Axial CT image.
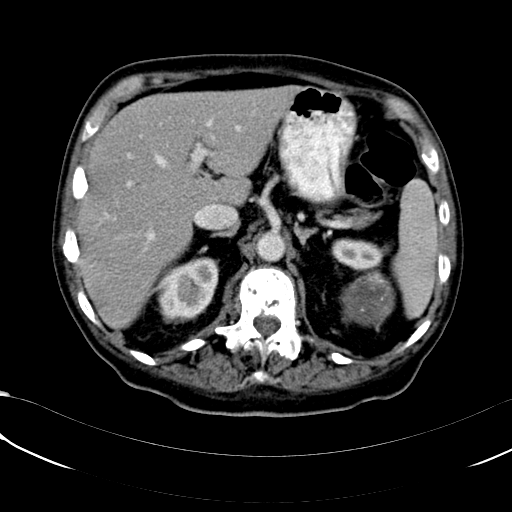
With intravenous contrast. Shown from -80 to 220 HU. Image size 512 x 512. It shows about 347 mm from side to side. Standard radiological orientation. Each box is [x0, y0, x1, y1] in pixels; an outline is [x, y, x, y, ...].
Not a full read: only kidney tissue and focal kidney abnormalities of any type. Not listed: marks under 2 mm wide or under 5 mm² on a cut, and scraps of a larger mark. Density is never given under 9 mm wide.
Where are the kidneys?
Right kidney [157, 256, 220, 319], cut through its upper pole. Left kidney [332, 239, 383, 275].
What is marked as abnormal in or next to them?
- Focal abnormality of the left kidney, 37 mm, outline [368, 273, 378, 273, 390, 285, 394, 296, 394, 307, 392, 312, 385, 320, 374, 325, 367, 325, 357, 321, 348, 320, 344, 313, 345, 305, 341, 299, 350, 284, 354, 283]; average density 40 HU, darker than the nearby kidney tissue (about 135 HU).
No focal abnormality is recorded in the right kidney on this cut.